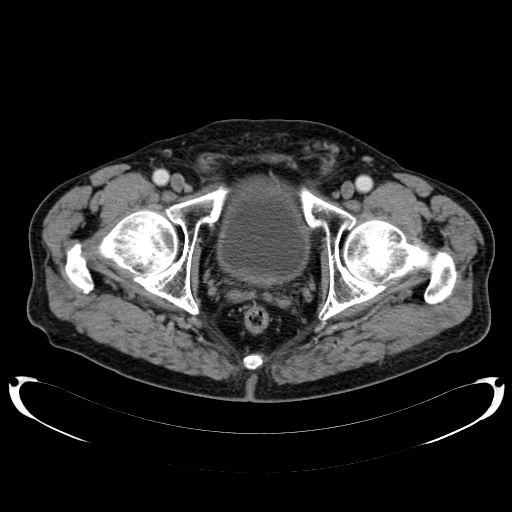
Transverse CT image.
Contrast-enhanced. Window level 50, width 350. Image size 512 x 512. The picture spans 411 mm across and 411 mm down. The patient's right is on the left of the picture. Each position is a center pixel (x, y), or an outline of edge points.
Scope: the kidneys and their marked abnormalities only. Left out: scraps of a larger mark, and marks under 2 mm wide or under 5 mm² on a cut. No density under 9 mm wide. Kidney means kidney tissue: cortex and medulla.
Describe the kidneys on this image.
No kidney is on this slice, which lies roughly 15 cm below the level of the kidneys.